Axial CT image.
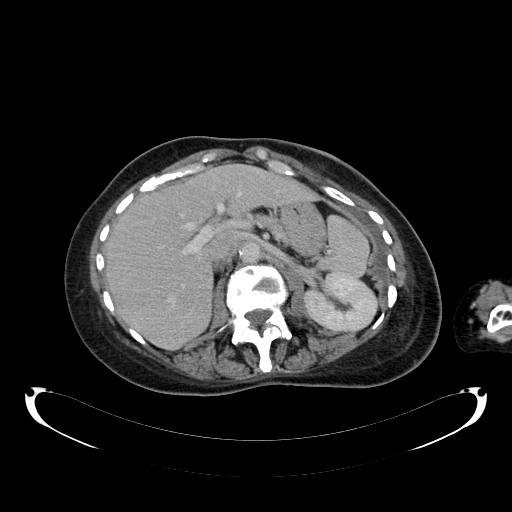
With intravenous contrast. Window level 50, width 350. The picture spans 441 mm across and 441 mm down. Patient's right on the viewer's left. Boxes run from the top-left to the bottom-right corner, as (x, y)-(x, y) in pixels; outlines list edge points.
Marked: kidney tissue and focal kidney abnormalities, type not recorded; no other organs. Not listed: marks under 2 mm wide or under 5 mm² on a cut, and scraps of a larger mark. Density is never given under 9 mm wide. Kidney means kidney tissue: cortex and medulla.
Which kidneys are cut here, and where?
No right kidney on this image. Left kidney tissue: outline (328, 273) (347, 273) (365, 283) (374, 291) (376, 299) (378, 301) (378, 310) (371, 324) (361, 330) (353, 332) (333, 331) (317, 324) (308, 314) (304, 302) (304, 296) (305, 293) (309, 290) (314, 290) (322, 294) (330, 304) (334, 305) (344, 313) (351, 309) (351, 305) (349, 303) (344, 304) (326, 293) (324, 289) (324, 283).
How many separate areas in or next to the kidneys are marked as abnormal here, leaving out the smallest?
None.
No focal abnormality is marked in the left kidney on this image.